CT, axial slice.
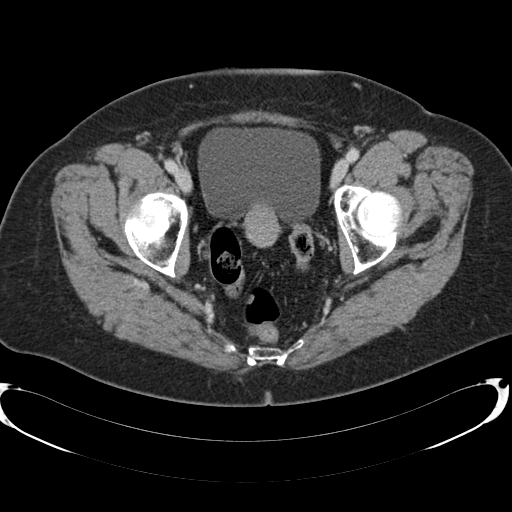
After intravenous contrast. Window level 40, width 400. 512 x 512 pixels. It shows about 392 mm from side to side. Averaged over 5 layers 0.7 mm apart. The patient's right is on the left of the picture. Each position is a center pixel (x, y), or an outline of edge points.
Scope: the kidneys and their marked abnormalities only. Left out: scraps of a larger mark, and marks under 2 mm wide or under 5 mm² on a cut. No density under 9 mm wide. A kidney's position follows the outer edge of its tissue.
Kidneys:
The slice lies below the level of the kidneys, by about 14 cm; no kidney tissue is cut.